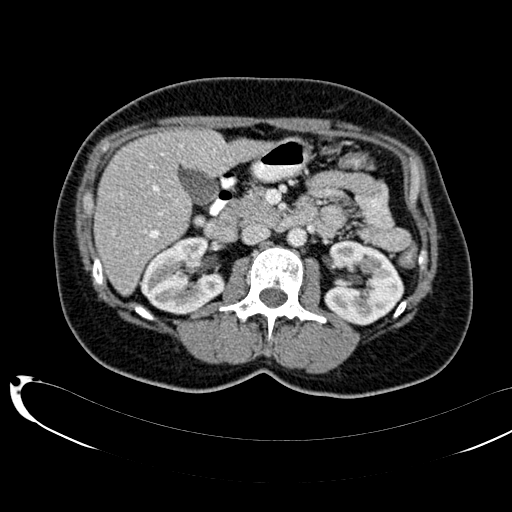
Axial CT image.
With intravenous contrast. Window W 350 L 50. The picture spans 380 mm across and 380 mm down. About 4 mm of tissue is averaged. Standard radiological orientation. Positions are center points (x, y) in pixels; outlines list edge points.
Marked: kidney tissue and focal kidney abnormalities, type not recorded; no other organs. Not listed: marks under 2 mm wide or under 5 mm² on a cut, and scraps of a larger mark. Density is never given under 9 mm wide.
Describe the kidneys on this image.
Right kidney tissue: outline (191, 238) (205, 239) (207, 247) (199, 256) (189, 262) (184, 263) (179, 269) (192, 286) (195, 285) (205, 277) (218, 275) (224, 282) (224, 289) (200, 308) (190, 311) (186, 314) (175, 313) (163, 308) (159, 308) (155, 306) (143, 293) (142, 284) (147, 268) (150, 262) (162, 252) (175, 246) (181, 241), cut through its middle third. Left kidney tissue: outline (342, 241) (359, 243) (362, 246) (376, 249) (376, 251) (384, 256) (392, 265) (402, 283) (402, 294) (393, 307) (388, 312) (369, 324) (356, 324) (347, 320) (335, 313) (326, 303) (328, 293) (334, 290) (339, 283) (342, 283) (350, 289) (360, 290) (363, 295) (366, 294) (370, 289) (370, 281) (372, 280) (372, 277) (370, 274) (363, 272) (357, 264) (352, 267) (345, 266) (342, 268) (335, 265) (332, 259) (331, 250) (334, 245), cut through its middle third.
No focal abnormality is recorded in either kidney on this cut.